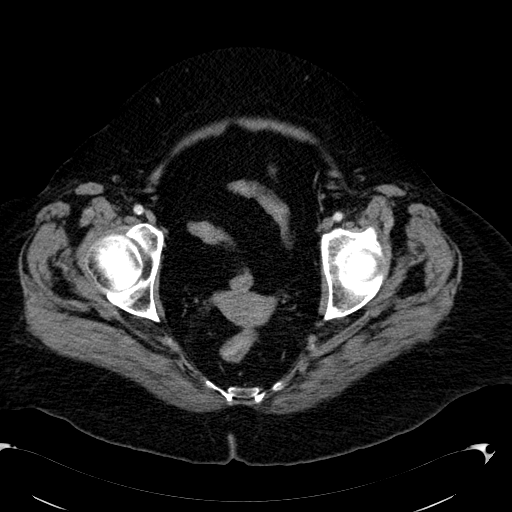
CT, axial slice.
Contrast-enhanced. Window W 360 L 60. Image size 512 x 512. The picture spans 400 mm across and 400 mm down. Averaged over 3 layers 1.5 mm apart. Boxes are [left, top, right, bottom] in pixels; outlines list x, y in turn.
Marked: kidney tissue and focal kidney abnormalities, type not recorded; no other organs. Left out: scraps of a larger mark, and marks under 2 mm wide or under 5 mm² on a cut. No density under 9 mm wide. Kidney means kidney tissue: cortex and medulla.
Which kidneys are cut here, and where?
The slice lies below the level of the kidneys, by about 16 cm; no kidney tissue is cut.
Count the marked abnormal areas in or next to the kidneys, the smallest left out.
None.